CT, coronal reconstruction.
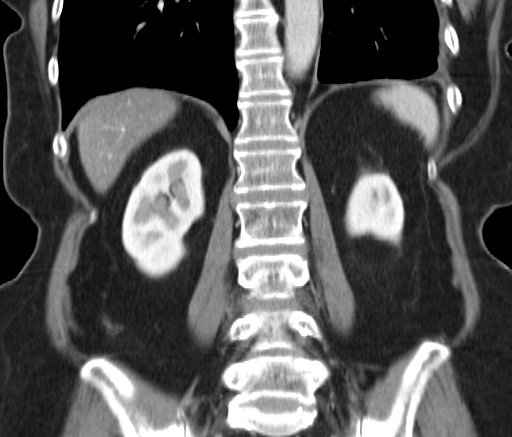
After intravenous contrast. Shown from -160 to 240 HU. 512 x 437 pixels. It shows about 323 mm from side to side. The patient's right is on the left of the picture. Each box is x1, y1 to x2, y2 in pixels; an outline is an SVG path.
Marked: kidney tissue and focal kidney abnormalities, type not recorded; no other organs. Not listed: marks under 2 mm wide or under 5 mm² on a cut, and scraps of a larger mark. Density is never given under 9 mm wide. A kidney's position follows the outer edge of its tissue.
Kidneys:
Right kidney tissue: outline M183 147L188 148L199 161L201 171V191L203 209L201 216L198 217L191 224L184 235L182 240L183 249L179 259L166 271L152 274L147 272L143 268L139 261L129 252L124 244L122 238L123 218L125 215L127 205L134 192V189L139 184L141 179L149 169L158 160L174 150H178Z. Left kidney tissue: outline M370 175L385 176L389 178L392 181L403 203L402 228L398 236L395 238L378 237L370 231L366 232L364 234L354 233L348 228L350 199L359 180Z.
No focal abnormality is marked in either kidney on this image.